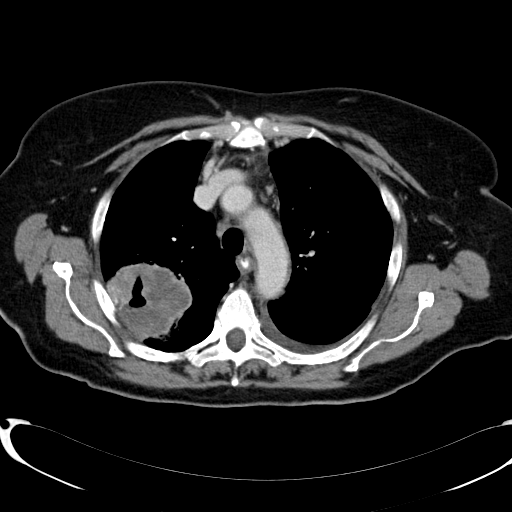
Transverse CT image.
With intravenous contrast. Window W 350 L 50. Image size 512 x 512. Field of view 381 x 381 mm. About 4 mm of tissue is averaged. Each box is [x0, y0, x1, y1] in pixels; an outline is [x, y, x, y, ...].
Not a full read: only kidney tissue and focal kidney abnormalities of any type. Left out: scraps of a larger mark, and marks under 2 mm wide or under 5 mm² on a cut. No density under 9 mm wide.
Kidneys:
No kidney is on this slice, which lies roughly 18 cm above the level of the kidneys.